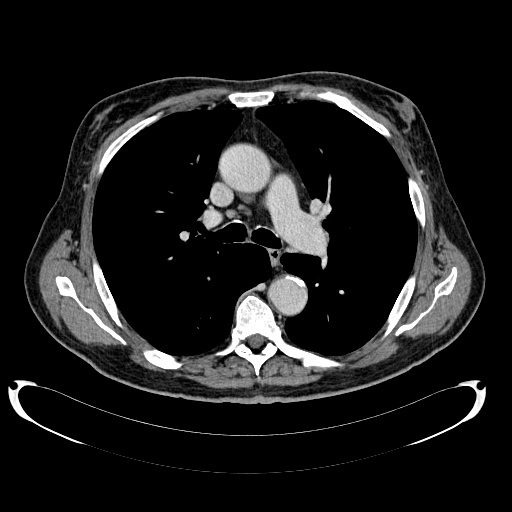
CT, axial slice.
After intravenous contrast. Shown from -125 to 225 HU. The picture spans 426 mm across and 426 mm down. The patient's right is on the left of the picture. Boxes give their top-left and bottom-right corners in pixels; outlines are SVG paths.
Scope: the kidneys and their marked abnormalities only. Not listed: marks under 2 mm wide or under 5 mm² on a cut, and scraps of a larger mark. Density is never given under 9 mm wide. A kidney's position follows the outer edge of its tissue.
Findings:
This slice is roughly 16 cm above the level of the kidneys and shows no kidney.